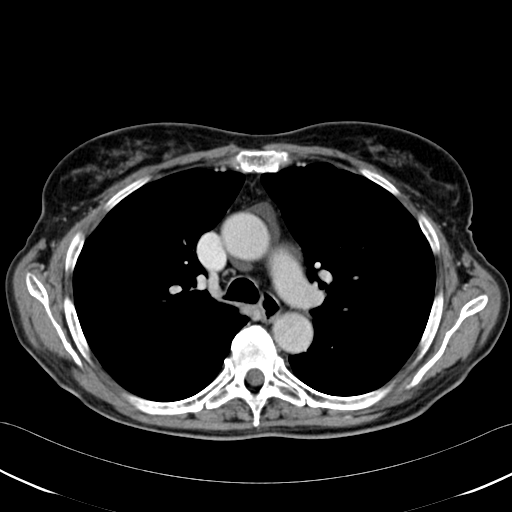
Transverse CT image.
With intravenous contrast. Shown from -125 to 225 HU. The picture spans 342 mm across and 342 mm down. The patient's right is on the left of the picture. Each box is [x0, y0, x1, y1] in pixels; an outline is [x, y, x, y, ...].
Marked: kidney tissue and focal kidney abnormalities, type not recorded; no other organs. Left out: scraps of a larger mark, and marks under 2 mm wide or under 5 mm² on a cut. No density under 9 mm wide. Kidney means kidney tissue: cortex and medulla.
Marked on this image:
The slice lies above the level of the kidneys, by about 17 cm; no kidney tissue is cut.